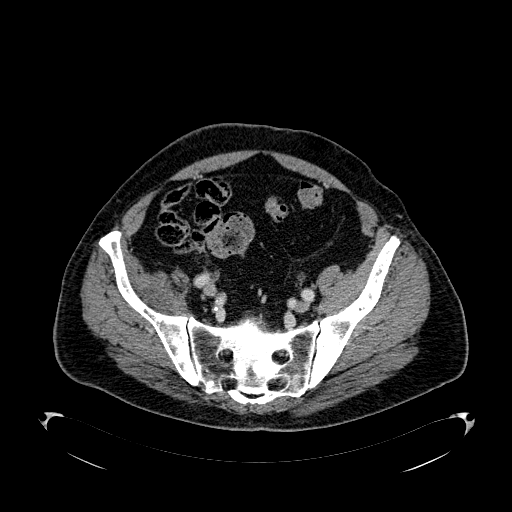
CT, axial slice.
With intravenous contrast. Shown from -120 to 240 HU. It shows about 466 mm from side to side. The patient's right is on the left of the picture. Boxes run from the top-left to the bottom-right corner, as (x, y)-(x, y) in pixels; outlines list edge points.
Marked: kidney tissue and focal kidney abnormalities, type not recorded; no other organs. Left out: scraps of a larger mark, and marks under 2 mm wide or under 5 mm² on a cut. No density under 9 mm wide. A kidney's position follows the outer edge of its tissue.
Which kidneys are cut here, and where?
No kidney is on this slice, which lies about 13 cm below the level of the kidneys.
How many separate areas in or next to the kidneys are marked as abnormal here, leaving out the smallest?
None.